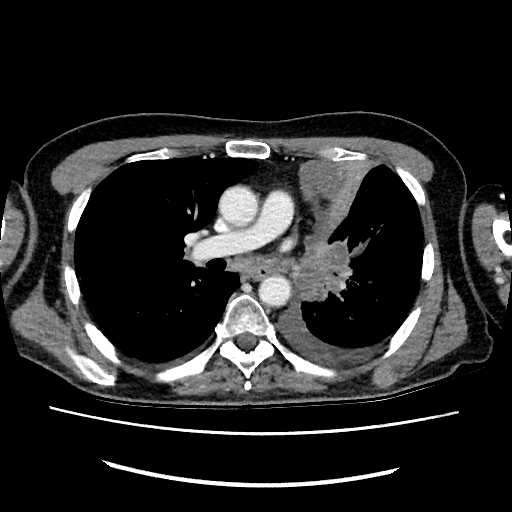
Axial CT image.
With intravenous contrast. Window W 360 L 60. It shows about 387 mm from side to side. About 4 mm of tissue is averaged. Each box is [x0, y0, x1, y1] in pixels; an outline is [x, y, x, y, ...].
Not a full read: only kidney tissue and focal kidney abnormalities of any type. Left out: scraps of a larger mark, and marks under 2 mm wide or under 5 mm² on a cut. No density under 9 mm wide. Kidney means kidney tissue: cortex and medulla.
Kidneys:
This slice is roughly 16 cm above the level of the kidney and shows no kidney.